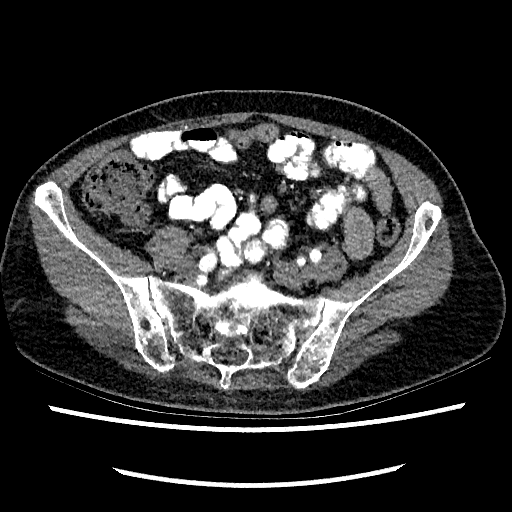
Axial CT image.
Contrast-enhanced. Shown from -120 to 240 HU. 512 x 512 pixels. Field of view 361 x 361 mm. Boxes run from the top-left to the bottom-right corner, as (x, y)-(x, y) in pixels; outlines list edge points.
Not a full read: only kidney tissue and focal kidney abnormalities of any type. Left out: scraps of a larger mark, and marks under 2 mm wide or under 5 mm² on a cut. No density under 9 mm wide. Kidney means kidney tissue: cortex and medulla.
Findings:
This slice is roughly 4 cm below the level of the kidneys and shows no kidney.